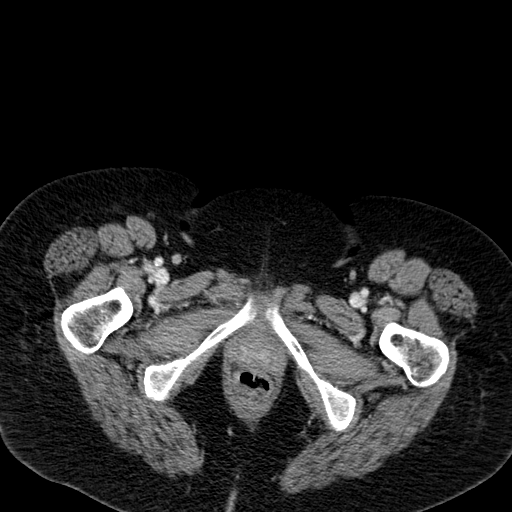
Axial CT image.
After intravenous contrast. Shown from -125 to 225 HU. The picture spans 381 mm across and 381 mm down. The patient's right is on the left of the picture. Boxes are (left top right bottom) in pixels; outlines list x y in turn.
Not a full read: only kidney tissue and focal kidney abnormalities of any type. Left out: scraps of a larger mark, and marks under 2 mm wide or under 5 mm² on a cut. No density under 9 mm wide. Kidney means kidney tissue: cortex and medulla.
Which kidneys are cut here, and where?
No kidney is on this slice, which lies roughly 19 cm below the level of the kidneys.
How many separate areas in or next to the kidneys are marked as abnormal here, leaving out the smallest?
None.